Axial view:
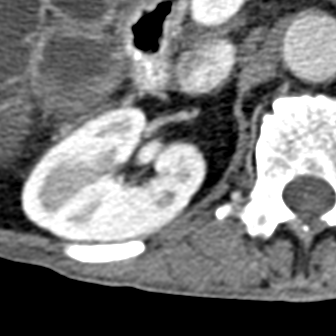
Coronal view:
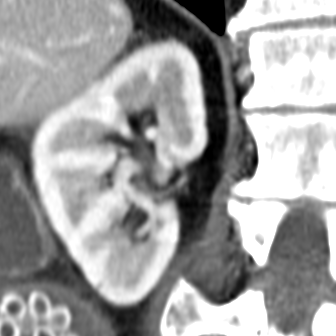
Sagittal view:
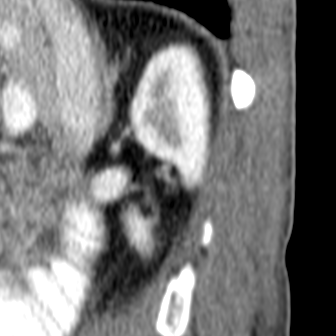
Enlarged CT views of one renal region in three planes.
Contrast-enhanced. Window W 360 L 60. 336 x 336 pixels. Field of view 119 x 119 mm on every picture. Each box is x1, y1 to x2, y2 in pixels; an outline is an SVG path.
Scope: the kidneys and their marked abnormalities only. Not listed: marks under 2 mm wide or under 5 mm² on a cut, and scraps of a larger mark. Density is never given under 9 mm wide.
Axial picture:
Right kidney tissue: x1=20 y1=105 x2=207 y2=244; the slice crosses its middle third.
No abnormality is recorded in the right kidney on this cut.
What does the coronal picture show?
Right kidney tissue: x1=31 y1=37 x2=210 y2=308.
No focal abnormality is marked in the right kidney on this image.
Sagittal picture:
Right kidney tissue: in two parts, x1=123 y1=206 x2=156 y2=253 and outline M176 45L185 46L195 53L196 62L205 81V99L208 107L210 144L201 178L198 184L194 187L187 185L176 166L160 161L154 153L147 152L143 148L138 141L131 118L139 95L140 87L156 53L165 48Z.
No abnormality is recorded in the right kidney on this cut.